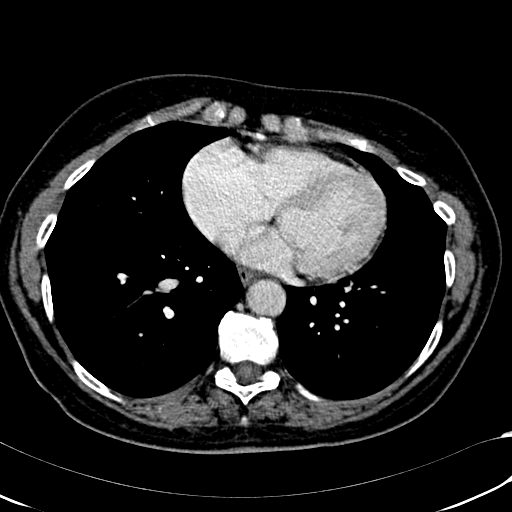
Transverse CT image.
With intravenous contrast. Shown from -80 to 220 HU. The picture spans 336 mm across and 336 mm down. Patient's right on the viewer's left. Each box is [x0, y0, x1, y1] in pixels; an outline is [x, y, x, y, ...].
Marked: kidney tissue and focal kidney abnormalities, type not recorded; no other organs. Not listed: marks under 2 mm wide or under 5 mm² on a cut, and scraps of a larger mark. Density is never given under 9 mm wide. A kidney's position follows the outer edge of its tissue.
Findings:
The slice lies above the level of the kidneys, by about 8 cm; no kidney tissue is cut.